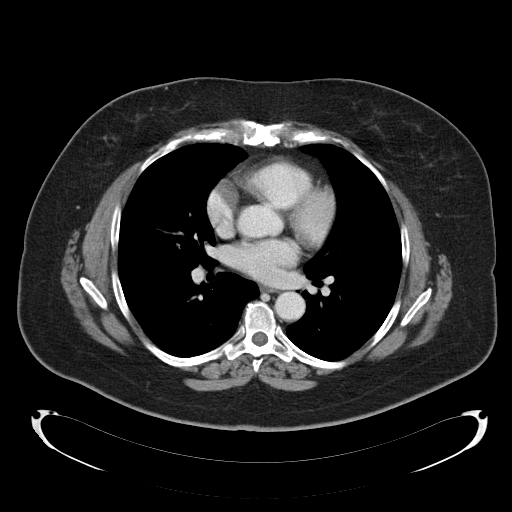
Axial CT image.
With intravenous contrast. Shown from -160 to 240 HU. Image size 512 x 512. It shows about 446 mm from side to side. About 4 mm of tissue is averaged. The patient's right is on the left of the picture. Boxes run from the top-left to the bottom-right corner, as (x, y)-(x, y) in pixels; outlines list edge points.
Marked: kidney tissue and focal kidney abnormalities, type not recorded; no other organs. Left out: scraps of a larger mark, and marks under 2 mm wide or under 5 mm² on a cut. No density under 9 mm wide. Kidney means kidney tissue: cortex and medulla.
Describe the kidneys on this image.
The slice lies above the level of the kidneys, by about 14 cm; no kidney tissue is cut.